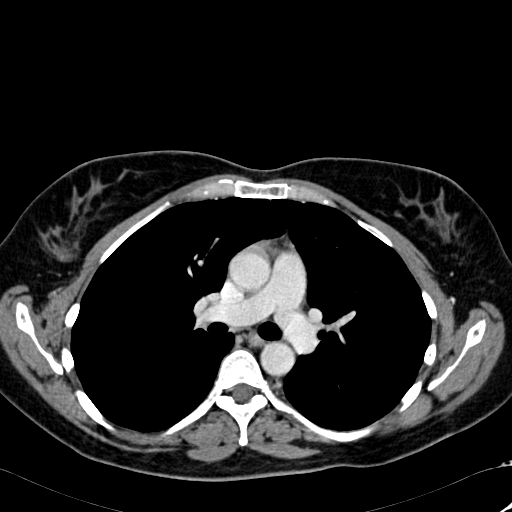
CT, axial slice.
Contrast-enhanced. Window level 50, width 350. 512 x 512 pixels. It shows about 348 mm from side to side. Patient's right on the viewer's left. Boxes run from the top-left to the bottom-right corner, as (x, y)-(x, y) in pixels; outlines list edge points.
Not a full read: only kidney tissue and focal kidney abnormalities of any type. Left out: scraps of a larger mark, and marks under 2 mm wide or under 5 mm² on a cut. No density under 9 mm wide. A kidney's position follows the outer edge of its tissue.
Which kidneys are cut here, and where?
No kidney is on this slice, which lies roughly 15 cm above the level of the kidneys.
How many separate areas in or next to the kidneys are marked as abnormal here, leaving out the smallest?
None.